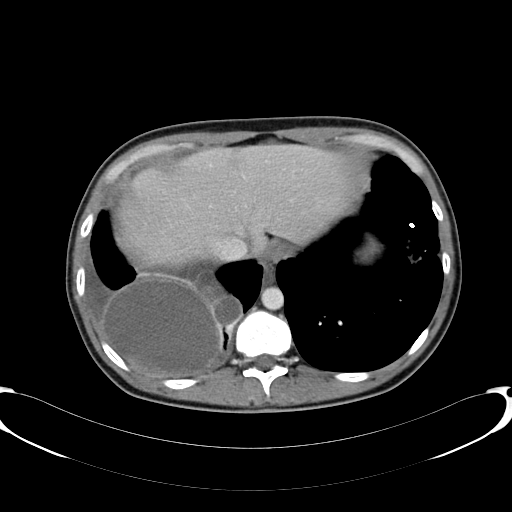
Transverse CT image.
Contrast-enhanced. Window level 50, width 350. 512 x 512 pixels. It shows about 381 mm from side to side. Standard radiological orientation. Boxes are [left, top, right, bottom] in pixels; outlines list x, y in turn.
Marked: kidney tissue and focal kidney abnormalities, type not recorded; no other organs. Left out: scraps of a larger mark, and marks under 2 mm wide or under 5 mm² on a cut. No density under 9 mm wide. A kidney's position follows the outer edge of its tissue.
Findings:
This slice is roughly 3 cm above the level of the kidneys and shows no kidney.